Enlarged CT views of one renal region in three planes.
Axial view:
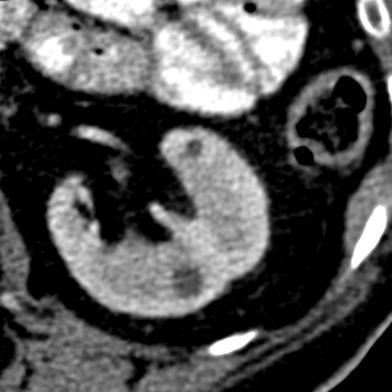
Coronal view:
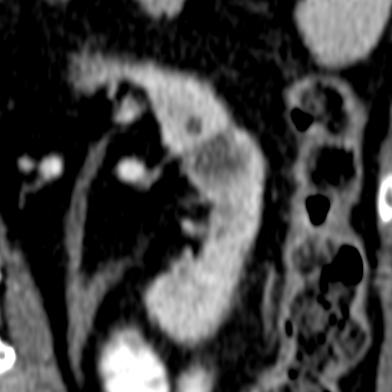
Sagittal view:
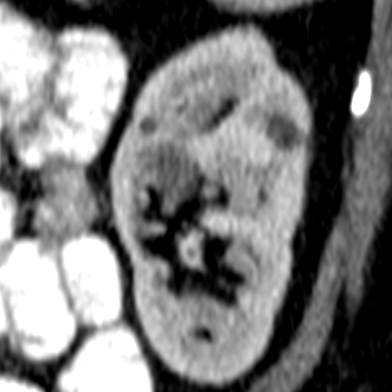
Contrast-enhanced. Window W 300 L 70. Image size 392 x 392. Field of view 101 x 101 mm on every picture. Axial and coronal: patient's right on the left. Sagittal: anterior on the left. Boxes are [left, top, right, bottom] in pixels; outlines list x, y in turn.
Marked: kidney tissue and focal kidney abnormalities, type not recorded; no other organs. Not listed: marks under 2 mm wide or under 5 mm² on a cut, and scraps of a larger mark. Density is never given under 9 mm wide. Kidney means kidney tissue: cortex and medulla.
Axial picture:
Left kidney [44, 124, 272, 322].
- 9 x 9 mm focal abnormality of the left kidney, posterior part, at [169, 262, 205, 301].
- Focal abnormality of the left kidney, anterior part, 5 x 4 mm, at [183, 139, 203, 161].
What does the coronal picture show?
Left kidney [128, 65, 269, 343].
- 14 x 11 mm focal abnormality of the left kidney, mid portion, at [184, 134, 244, 182].
- Focal abnormality of the left kidney, at [184, 115, 203, 136]; smaller than 5 mm in this plane.
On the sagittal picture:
Left kidney tissue: [108, 24, 316, 391].
- Left renal focal abnormality, at [139, 115, 160, 136]; under 5 mm on this cut.
- The left kidney has a focal abnormality of 15 x 12 mm, anterior mid portion, at [143, 142, 201, 200].
- The left kidney has a focal abnormality of 12 x 7 mm, posterior part, at [263, 108, 305, 154].
The focal abnormality at [183, 139, 203, 161] (axial), [184, 115, 203, 136] (coronal) and [139, 115, 160, 136] (sagittal) is one and the same: left kidney, anterior mid portion, transverse 4 mm, AP 5 mm, craniocaudal 4 mm.